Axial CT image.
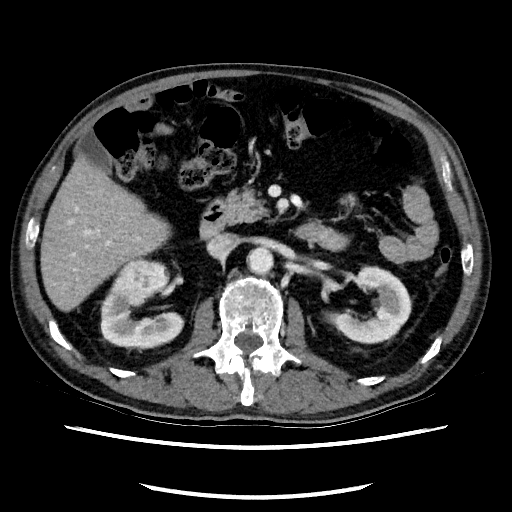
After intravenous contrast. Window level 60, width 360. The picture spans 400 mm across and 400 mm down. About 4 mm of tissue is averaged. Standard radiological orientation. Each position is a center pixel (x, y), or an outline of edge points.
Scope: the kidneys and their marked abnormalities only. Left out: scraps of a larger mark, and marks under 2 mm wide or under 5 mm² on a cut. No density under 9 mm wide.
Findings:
Right kidney tissue: outline (138, 260) (147, 261) (151, 264) (163, 265) (165, 268) (165, 275) (168, 276) (168, 282) (166, 283) (163, 291) (147, 294) (145, 300) (141, 303) (130, 306) (129, 318) (137, 323) (138, 321) (141, 321) (143, 319) (154, 319) (156, 316) (174, 312) (175, 314) (182, 317) (183, 320) (182, 329) (173, 339) (163, 344) (158, 344) (155, 347) (142, 349) (136, 347) (129, 348) (119, 346) (118, 344) (113, 344) (109, 342) (107, 339) (105, 339) (101, 330) (102, 302) (108, 295) (120, 271) (129, 262); the slice crosses its middle third. Left kidney tissue: outline (365, 266) (376, 266) (377, 268) (389, 271) (391, 274) (396, 276) (401, 280) (404, 287) (407, 289) (408, 295) (410, 296) (411, 300) (411, 312) (406, 323) (401, 327) (401, 329) (394, 337) (385, 340) (384, 342) (356, 342) (355, 340) (346, 337) (340, 332) (331, 321) (325, 319) (325, 312) (349, 314) (354, 319) (361, 321) (366, 321) (374, 318) (376, 315) (376, 308) (380, 304) (380, 295) (378, 290) (370, 289) (367, 286) (361, 285) (357, 280) (358, 273), cut through its middle third.
Lesion of the right kidney, at center (137, 278); seen only at its margin on this cut. The right kidney has a lesion of 5 mm, anteromedial part, at center (167, 273).
No focal abnormality is marked in the left kidney on this image.
Summary: two marked lesions.